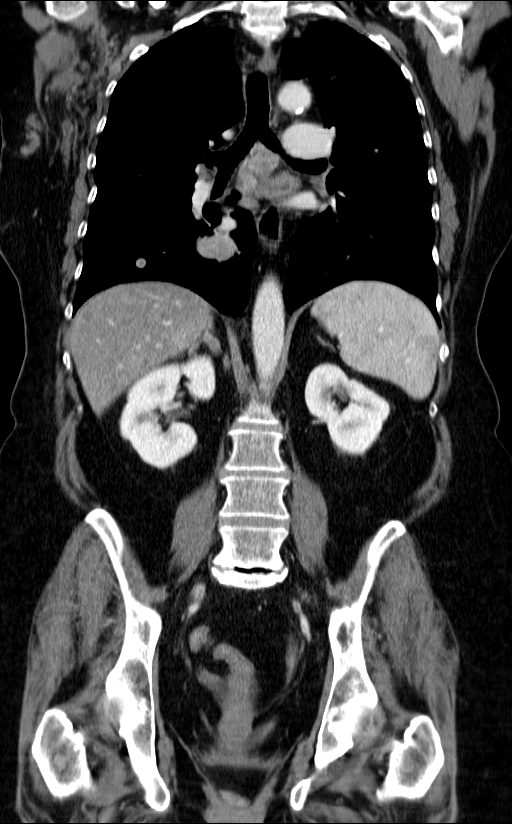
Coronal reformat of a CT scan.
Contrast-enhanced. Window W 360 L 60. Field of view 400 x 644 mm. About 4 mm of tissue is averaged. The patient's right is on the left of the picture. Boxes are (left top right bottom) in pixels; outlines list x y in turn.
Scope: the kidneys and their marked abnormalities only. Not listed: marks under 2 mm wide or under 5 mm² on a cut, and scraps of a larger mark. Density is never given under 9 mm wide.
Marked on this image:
Right kidney tissue: outline (199 357 208 358 214 371 215 387 211 398 208 401 202 401 195 398 191 394 189 389 190 381 184 374 181 374 178 382 178 387 172 402 166 408 159 409 156 412 158 421 162 429 165 433 174 423 188 424 195 431 196 445 190 453 179 460 173 466 168 468 159 468 145 461 134 448 132 443 125 438 121 432 121 415 128 402 129 392 133 386 142 378 155 370 159 370 171 365 182 365). Left kidney tissue: outline (324 364 331 364 338 367 349 379 361 383 362 385 382 398 389 406 388 417 385 420 378 437 370 447 362 454 351 454 341 450 330 437 329 430 326 423 329 422 317 418 308 409 305 399 305 388 308 378 311 372 316 367).
No focal abnormality is marked in either kidney on this image.